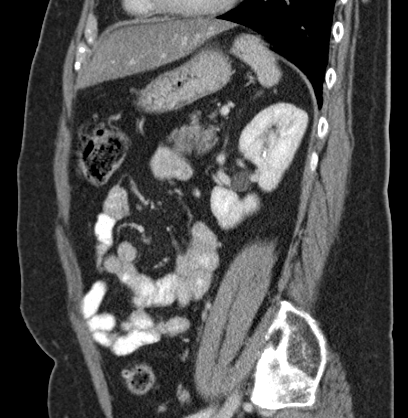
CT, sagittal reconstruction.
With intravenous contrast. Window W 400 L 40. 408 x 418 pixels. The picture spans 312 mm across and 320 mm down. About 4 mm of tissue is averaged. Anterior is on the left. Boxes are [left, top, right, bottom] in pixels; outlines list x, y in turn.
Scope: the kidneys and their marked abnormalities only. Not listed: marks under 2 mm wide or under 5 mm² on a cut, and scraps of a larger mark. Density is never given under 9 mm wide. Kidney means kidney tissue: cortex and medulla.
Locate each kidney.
Left kidney tissue: in two parts, outline [218, 186, 226, 188, 242, 200, 248, 196, 255, 195, 257, 197, 256, 209, 248, 215, 244, 216, 237, 224, 226, 228, 221, 227, 216, 220, 210, 206, 212, 191, 215, 187] and outline [277, 103, 288, 103, 294, 105, 307, 114, 308, 122, 294, 155, 287, 169, 276, 183, 276, 187, 270, 190, 263, 190, 258, 183, 258, 167, 252, 160, 248, 159, 245, 153, 240, 149, 239, 141, 240, 136, 247, 125, 260, 112].
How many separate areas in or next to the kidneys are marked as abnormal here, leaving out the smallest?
None.
No focal abnormality is marked in the left kidney on this image.